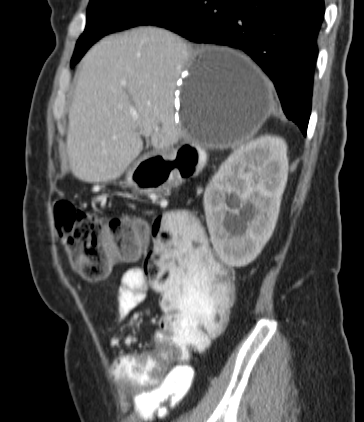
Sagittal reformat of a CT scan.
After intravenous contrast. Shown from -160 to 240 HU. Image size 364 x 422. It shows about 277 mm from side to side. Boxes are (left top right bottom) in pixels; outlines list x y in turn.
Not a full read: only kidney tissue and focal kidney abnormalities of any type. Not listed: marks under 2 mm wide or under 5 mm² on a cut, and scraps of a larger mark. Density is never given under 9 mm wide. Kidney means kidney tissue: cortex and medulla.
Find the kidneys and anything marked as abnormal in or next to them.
The right renal parenchyma is at (202 133 290 269).
The right kidney shows no marked focal abnormality here.